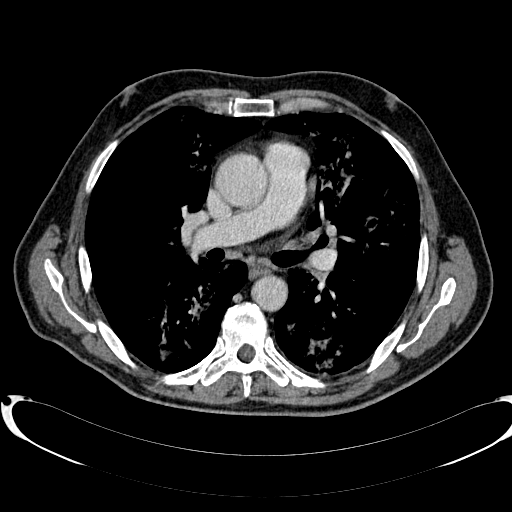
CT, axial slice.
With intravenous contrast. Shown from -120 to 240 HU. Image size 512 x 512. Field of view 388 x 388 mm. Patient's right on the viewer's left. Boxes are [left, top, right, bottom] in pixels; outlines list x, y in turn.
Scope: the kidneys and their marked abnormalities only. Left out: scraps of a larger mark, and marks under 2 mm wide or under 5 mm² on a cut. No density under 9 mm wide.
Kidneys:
This slice is about 17 cm above the level of the kidneys and shows no kidney.